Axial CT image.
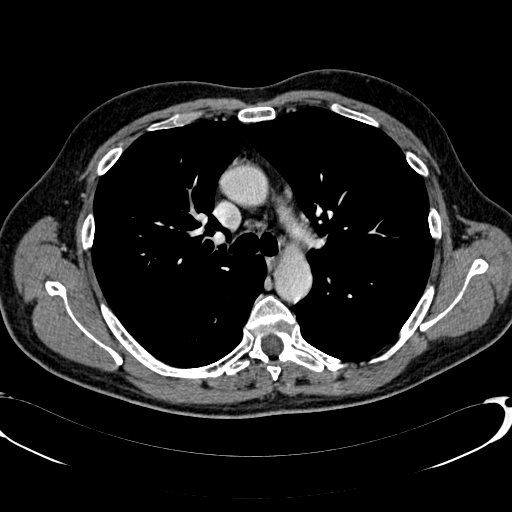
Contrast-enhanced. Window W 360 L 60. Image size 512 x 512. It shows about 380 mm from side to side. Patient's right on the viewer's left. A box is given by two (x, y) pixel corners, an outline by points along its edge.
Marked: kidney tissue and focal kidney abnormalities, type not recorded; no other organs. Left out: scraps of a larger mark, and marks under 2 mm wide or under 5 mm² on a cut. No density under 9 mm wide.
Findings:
This slice is about 15 cm above the level of the kidneys and shows no kidney.